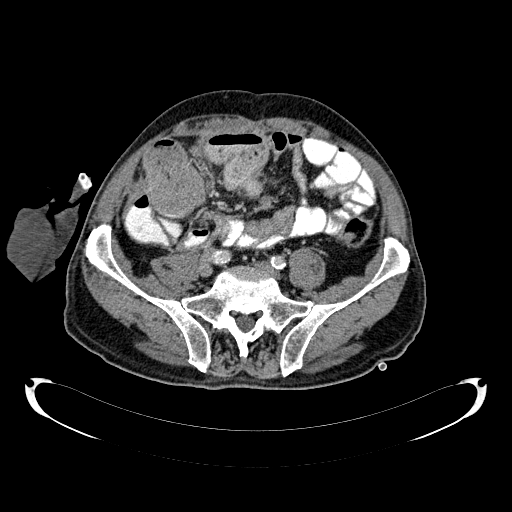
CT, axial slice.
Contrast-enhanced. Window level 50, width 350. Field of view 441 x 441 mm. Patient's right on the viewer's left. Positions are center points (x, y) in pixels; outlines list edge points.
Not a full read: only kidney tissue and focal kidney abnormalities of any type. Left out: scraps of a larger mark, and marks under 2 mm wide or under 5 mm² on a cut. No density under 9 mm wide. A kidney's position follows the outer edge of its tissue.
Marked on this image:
No kidney is on this slice, which lies less than 3 cm below the level of the kidneys.